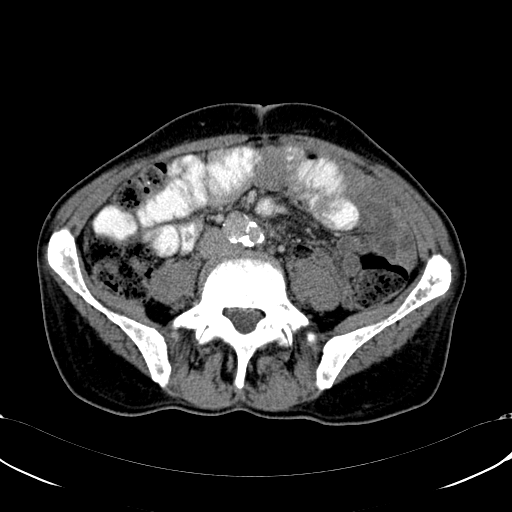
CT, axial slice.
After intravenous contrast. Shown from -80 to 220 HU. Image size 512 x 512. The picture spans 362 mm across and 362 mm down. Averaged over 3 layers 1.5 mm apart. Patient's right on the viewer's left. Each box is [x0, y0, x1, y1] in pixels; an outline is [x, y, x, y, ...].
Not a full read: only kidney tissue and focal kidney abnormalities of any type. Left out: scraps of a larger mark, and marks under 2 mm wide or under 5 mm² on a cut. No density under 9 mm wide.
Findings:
No kidney is on this slice, which lies about 3 cm below the level of the kidneys.